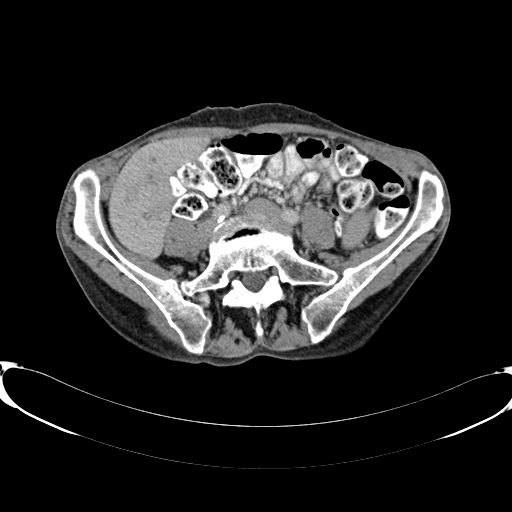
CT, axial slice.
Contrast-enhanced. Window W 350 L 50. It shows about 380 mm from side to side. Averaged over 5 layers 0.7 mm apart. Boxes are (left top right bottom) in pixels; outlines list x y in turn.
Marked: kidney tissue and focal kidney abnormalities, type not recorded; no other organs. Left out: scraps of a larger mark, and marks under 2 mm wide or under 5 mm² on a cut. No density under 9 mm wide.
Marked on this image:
No kidney is on this slice, which lies roughly 4 cm below the level of the kidneys.